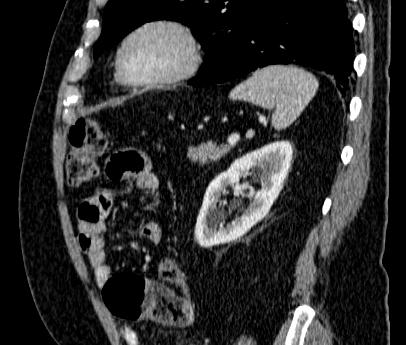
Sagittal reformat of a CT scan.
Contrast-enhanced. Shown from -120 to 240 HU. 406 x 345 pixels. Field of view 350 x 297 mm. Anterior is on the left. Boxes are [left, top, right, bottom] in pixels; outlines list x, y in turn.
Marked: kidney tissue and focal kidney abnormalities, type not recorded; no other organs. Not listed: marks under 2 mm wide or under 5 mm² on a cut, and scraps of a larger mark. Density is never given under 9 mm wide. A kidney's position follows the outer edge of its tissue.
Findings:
Left kidney tissue: [193, 139, 295, 251].
The left kidney has an abnormality of 1.9 x 1.5 cm, anterior lower pole, at [204, 206, 225, 224]; mean about 5 HU, lower than the kidney tissue beside it (about 110 HU).